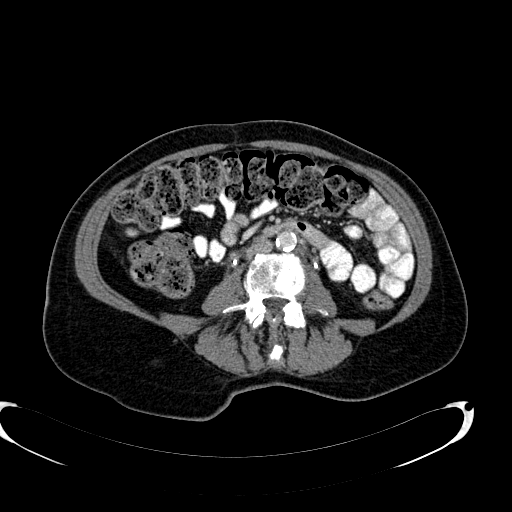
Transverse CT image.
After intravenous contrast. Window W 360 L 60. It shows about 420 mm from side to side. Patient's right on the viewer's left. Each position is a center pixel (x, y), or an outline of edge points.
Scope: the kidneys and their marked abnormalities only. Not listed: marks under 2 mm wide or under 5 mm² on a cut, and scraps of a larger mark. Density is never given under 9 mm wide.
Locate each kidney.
No kidney is on this slice, which lies less than 3 cm below the level of the kidneys.
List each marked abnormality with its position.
None.